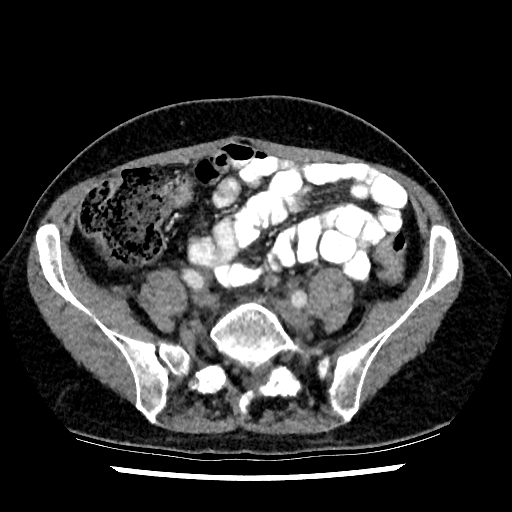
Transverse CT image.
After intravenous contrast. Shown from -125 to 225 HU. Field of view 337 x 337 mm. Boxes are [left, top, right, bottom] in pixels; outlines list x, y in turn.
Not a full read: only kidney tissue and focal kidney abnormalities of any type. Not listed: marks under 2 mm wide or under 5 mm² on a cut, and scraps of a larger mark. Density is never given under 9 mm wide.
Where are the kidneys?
This slice is roughly 6 cm below the level of the kidneys and shows no kidney.
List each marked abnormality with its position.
None.